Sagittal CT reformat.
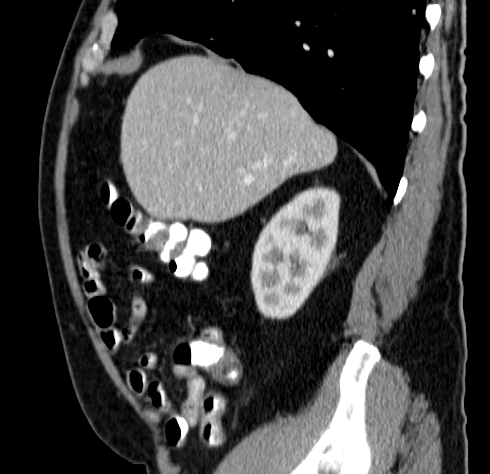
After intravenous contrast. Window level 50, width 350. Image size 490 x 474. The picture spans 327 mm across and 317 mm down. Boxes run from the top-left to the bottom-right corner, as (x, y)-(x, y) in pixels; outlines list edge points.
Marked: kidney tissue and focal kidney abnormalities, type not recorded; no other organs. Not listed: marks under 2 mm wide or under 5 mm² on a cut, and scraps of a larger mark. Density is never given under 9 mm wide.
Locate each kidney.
Right kidney tissue: (249, 184)-(342, 321).
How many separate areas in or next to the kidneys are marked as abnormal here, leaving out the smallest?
None.
No focal abnormality is marked in the right kidney on this image.